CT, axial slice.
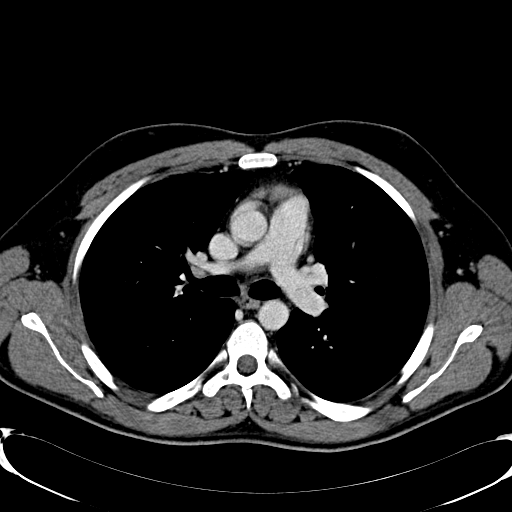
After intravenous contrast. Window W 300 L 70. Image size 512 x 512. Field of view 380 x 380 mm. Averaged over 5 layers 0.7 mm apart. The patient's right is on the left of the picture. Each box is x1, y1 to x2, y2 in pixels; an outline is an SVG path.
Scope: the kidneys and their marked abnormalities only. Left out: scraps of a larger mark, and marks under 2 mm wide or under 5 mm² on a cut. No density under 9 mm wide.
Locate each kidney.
The slice lies above the level of the kidneys, by roughly 15 cm; no kidney tissue is cut.
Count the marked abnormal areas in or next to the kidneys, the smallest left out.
None.